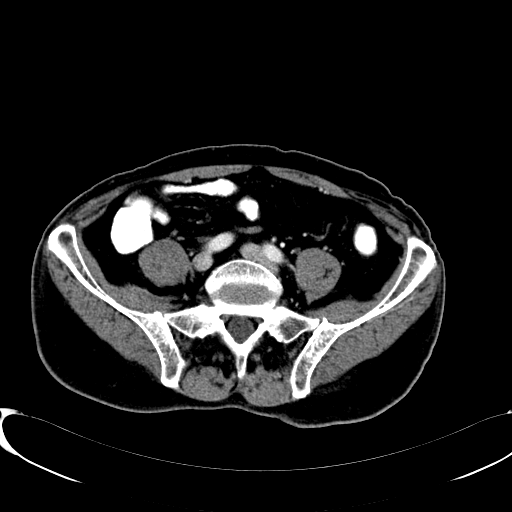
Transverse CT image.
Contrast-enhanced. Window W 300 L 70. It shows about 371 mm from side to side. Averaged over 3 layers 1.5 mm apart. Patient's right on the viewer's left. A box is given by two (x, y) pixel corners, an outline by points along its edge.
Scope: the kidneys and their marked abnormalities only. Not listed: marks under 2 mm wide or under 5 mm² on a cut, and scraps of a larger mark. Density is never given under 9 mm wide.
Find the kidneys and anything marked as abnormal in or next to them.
This slice is about 8 cm below the level of the kidneys and shows no kidney.